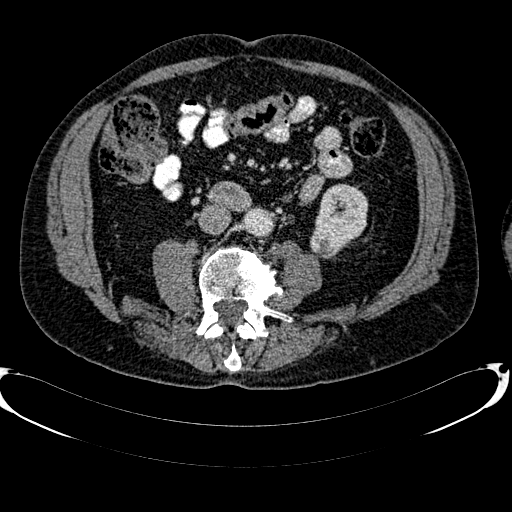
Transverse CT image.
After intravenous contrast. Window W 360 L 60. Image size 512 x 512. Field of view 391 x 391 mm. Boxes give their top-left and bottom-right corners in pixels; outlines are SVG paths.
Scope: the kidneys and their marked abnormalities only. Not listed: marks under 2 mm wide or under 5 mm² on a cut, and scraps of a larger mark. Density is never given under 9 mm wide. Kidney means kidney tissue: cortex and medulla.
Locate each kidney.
The right kidney ends at about this level. Left kidney tissue: outline M340 184H346L355 187L356 189L363 192L367 200L368 212L366 225L363 231L356 238L339 248V235L333 229L326 226L316 228V225L321 209L323 195L330 187Z, cut through its lower pole.
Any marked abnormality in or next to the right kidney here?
No.
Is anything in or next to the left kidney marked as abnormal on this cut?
Yes. The left kidney has a focal abnormality of 25 x 23 mm, posteromedial part, at x1=309 y1=225 x2=340 y2=259; about 100 HU inside, hypodense to the adjacent parenchyma (130 HU).